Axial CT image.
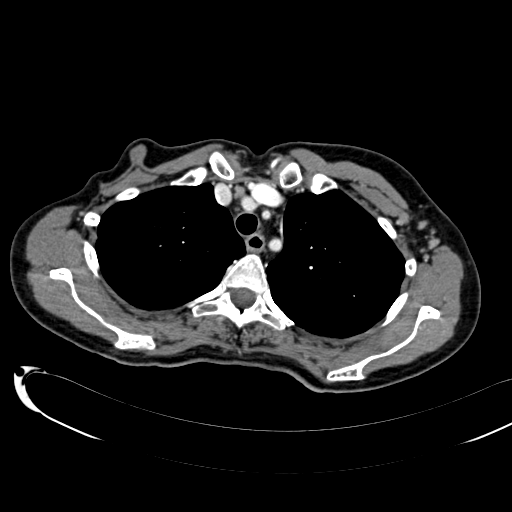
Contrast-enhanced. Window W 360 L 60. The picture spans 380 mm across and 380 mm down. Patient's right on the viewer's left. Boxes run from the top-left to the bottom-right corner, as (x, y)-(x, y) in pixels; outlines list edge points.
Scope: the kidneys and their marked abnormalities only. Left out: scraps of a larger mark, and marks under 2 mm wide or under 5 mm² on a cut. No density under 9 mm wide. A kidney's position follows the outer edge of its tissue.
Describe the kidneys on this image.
This slice is roughly 19 cm above the level of the kidneys and shows no kidney.